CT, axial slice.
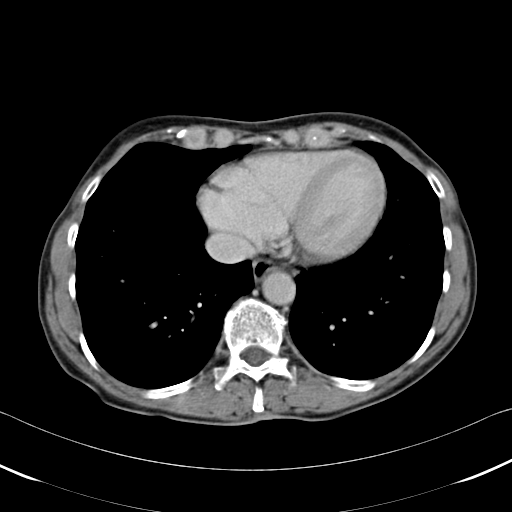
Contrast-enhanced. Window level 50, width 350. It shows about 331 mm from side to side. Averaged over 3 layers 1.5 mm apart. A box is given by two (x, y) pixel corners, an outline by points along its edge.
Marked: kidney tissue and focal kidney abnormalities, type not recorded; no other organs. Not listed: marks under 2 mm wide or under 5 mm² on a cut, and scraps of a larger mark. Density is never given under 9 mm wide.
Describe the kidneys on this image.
This slice is about 6 cm above the level of the kidneys and shows no kidney.